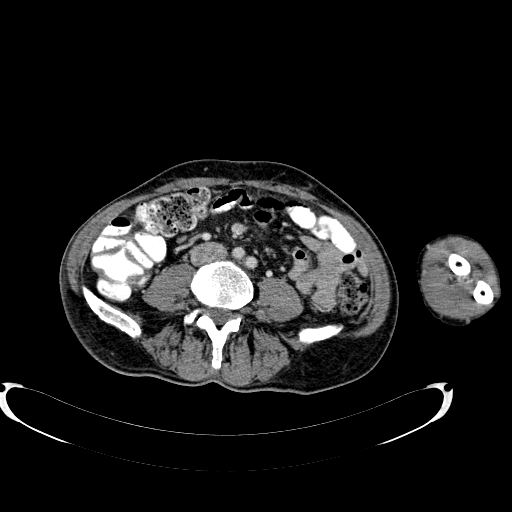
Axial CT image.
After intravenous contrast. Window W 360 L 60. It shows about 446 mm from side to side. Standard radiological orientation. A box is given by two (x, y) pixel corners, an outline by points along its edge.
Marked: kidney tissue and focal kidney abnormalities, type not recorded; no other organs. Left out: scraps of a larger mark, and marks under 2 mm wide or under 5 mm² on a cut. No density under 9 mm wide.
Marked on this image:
No kidney is on this slice, which lies less than 3 cm below the level of the kidneys.